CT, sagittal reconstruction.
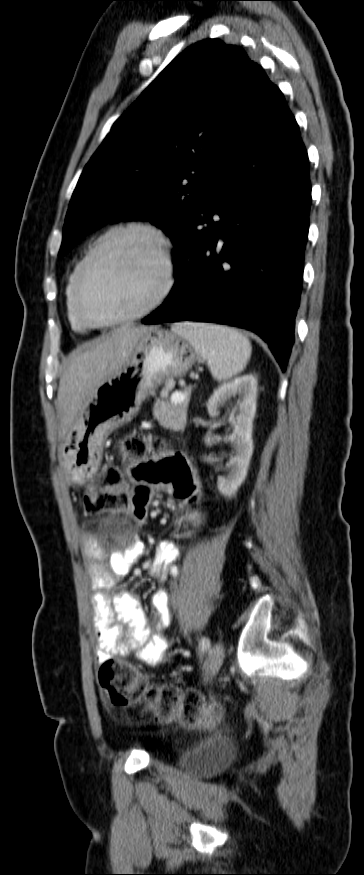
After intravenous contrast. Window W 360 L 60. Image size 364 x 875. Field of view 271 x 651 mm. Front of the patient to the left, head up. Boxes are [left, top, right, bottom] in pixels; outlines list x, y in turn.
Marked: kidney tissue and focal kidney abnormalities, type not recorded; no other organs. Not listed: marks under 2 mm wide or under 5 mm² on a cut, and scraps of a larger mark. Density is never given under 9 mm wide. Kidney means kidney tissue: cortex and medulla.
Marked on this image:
Left kidney [205, 372, 260, 499].
No abnormality is recorded in the left kidney on this cut.